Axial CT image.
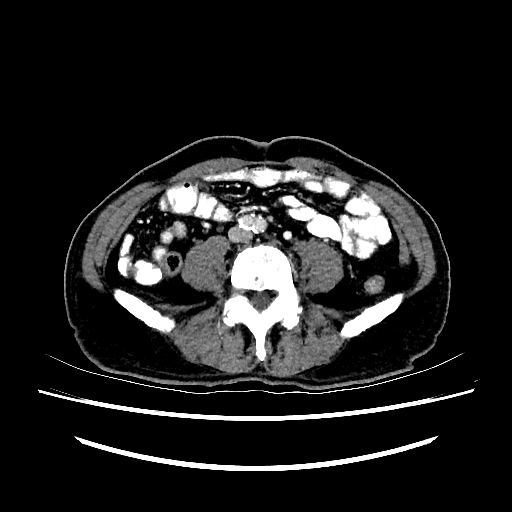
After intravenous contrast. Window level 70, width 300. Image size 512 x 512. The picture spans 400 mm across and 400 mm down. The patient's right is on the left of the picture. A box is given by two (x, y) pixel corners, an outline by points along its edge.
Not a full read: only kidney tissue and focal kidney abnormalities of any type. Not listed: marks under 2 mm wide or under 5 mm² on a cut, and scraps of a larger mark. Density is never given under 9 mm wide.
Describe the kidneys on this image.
The slice lies below the level of the kidneys, by less than 3 cm; no kidney tissue is cut.